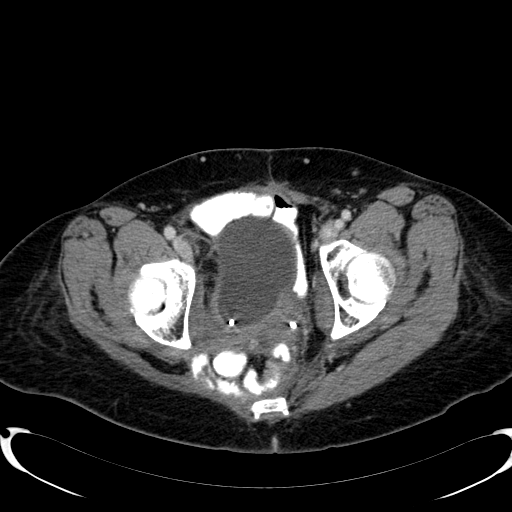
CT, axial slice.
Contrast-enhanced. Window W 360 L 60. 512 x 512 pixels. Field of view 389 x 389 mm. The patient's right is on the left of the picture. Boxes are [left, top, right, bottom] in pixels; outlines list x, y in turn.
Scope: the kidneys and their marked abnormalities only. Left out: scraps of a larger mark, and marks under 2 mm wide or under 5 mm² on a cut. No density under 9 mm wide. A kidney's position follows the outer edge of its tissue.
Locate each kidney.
This slice is roughly 16 cm below the level of the kidneys and shows no kidney.
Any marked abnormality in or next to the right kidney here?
No.
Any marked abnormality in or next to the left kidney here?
No.